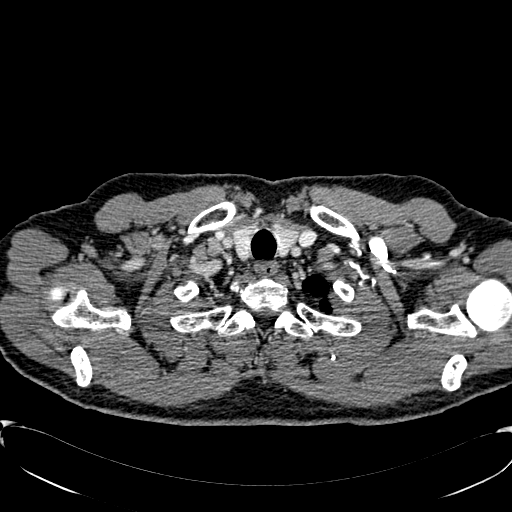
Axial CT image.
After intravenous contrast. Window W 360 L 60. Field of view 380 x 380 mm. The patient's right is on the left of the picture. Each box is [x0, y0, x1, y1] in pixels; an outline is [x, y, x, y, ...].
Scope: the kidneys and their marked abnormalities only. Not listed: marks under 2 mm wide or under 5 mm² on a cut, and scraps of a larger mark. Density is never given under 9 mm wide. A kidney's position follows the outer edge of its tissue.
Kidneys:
No kidney is on this slice, which lies roughly 26 cm above the level of the kidney.